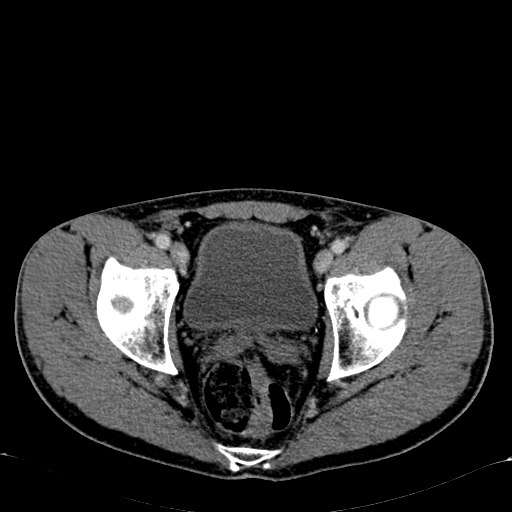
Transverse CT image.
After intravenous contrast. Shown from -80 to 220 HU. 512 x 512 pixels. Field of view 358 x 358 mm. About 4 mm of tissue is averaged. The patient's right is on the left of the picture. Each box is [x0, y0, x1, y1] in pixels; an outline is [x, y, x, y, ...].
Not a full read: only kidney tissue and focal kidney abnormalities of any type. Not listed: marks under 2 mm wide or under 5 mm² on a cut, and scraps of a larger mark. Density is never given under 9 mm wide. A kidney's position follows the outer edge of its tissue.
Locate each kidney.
The slice lies below the level of the kidney, by about 15 cm; no kidney tissue is cut.
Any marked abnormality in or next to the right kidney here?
No.
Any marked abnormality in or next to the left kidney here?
No.